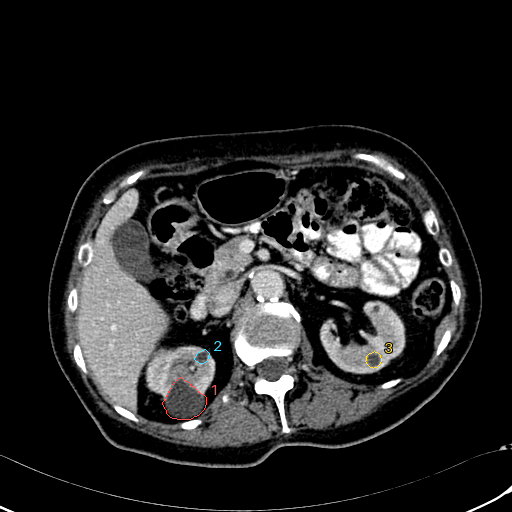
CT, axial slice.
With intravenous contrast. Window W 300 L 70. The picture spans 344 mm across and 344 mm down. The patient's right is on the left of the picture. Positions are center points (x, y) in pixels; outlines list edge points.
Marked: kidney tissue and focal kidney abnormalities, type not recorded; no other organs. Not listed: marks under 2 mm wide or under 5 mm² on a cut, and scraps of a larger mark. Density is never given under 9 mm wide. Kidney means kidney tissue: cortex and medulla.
Right kidney tissue: outline (182, 347) (201, 348) (203, 352) (199, 354) (196, 358) (200, 362) (205, 361) (207, 355) (210, 354) (216, 366) (214, 378) (211, 381) (210, 385) (208, 386) (207, 390) (204, 392) (204, 396) (198, 394) (188, 384) (181, 379) (173, 386) (164, 402) (162, 395) (150, 390) (149, 386) (147, 385) (148, 364) (152, 357) (160, 350) (177, 350); the slice crosses its upper pole. Left kidney tissue: outline (376, 301) (384, 302) (385, 304) (387, 304) (402, 320) (403, 325) (405, 326) (405, 347) (403, 348) (402, 353) (396, 359) (391, 360) (383, 369) (381, 369) (378, 372) (373, 372) (372, 374) (354, 374) (353, 372) (344, 371) (343, 369) (336, 366) (332, 362) (332, 360) (327, 356) (326, 351) (323, 347) (323, 343) (320, 339) (321, 324) (327, 319) (334, 320) (335, 324) (333, 325) (332, 330) (333, 337) (336, 341) (341, 342) (341, 344) (344, 347) (345, 345) (352, 344) (353, 342) (360, 345) (365, 345) (368, 343) (368, 339) (366, 338) (366, 335) (374, 335) (375, 331) (372, 327) (371, 321) (363, 313) (363, 305) (366, 302).
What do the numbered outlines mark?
1. 28 x 27 mm focal abnormality of the right kidney, posterior part, attenuation near 10 HU, close to water in density.
2. The right kidney has a focal abnormality of 9 x 6 mm, anteromedial part.
3. The left kidney has a focal abnormality of 9 x 8 mm, posterior part.
Marked but not outlined on the picture:
5 x 4 mm focal abnormality of the left kidney, anterior part, at center (376, 309).